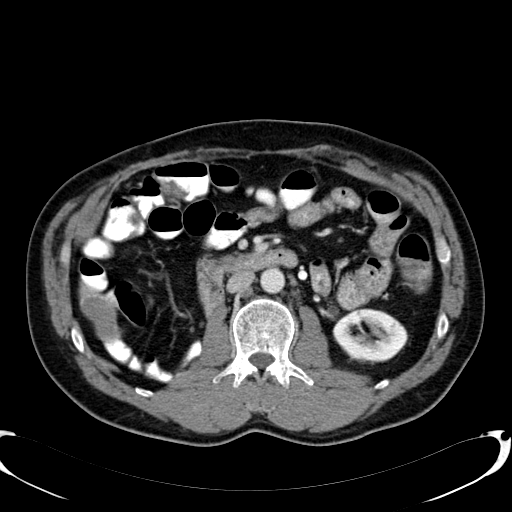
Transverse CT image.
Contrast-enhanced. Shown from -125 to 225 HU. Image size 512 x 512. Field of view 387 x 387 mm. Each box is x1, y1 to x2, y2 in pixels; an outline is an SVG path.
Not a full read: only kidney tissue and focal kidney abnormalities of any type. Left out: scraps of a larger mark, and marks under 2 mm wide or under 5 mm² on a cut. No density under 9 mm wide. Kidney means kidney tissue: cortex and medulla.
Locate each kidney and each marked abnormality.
The right kidney is not seen on this cut. Left kidney tissue: x1=331 y1=307 x2=410 y2=363, at the level of its lower pole.
- Left renal focal lesion, at x1=356 y1=310 x2=361 y2=316; under 5 mm on this cut.
- Left renal focal lesion, at x1=358 y1=359 x2=367 y2=364; seen only at its margin on this cut.